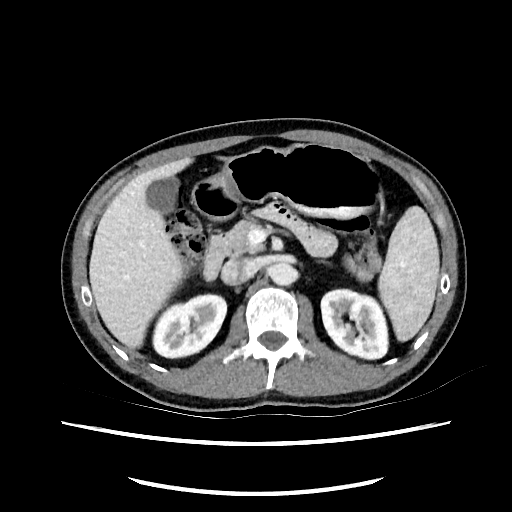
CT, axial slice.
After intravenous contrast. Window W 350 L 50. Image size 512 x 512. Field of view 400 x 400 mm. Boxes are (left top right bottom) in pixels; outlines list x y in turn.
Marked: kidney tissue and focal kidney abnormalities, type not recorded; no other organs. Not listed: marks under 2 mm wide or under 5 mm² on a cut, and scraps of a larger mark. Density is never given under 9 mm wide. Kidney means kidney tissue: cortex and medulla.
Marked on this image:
Right kidney (152 293 229 361); the slice crosses its upper pole. Left kidney tissue: (318 287 390 362).
No focal lesion is recorded in either kidney on this cut.